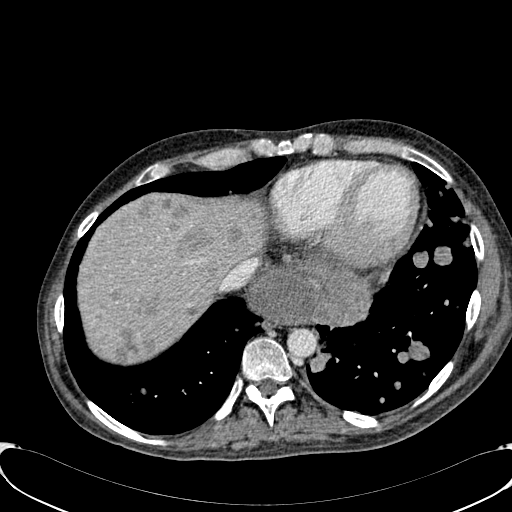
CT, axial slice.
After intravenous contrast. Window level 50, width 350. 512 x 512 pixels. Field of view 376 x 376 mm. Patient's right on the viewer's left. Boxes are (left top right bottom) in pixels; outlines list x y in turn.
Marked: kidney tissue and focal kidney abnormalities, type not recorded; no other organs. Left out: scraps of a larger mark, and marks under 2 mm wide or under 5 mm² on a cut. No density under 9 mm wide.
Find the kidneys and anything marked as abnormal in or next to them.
This slice is roughly 7 cm above the level of the kidneys and shows no kidney.